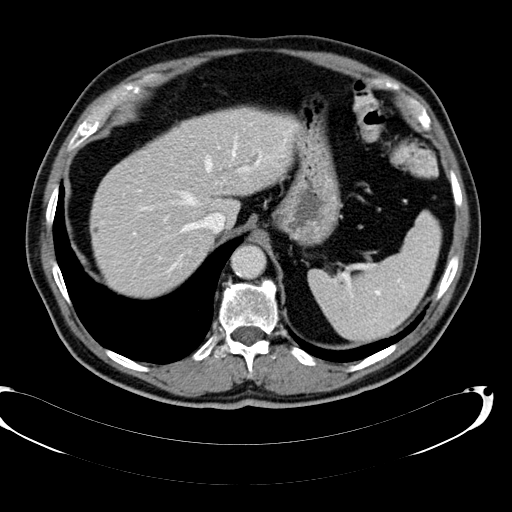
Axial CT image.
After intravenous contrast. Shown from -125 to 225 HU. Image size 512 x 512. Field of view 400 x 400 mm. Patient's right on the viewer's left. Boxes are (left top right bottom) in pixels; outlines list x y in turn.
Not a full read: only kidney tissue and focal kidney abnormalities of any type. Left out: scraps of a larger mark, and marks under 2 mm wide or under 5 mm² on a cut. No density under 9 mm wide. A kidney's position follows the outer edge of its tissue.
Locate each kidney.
No kidney is on this slice, which lies about 4 cm above the level of the kidney.
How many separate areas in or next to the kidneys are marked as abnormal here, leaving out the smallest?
None.